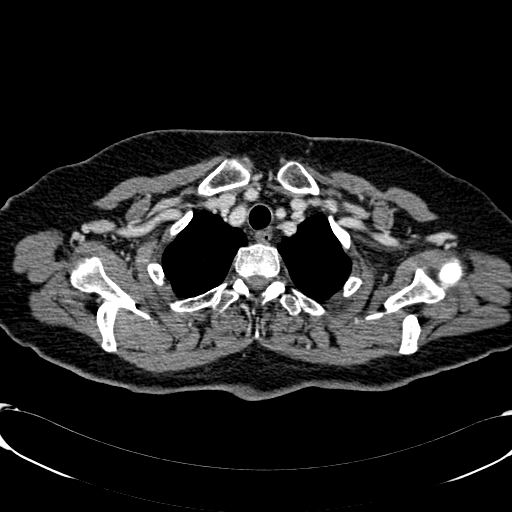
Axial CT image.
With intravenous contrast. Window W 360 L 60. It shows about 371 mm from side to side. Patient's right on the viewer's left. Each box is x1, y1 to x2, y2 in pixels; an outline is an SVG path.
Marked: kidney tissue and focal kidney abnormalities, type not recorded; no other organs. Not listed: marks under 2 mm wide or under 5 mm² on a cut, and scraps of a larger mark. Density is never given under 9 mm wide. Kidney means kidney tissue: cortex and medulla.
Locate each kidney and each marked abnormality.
No kidney is on this slice, which lies about 22 cm above the level of the kidneys.